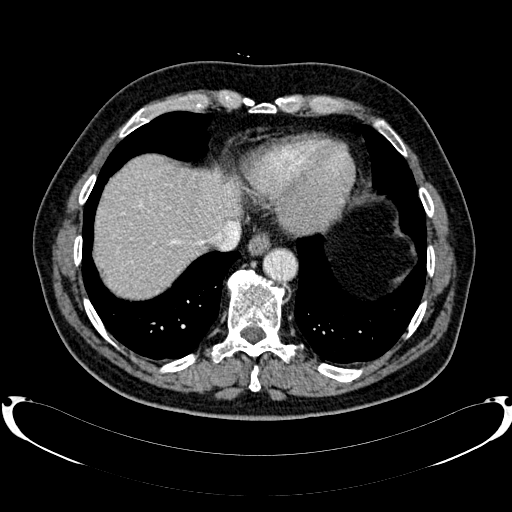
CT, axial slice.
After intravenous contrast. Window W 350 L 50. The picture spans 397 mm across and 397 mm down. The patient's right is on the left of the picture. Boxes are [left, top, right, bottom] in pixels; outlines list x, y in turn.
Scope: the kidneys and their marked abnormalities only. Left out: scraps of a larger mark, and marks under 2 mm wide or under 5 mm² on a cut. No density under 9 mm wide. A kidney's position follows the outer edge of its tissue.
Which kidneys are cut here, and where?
This slice is about 7 cm above the level of the kidneys and shows no kidney.
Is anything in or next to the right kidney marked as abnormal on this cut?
No.
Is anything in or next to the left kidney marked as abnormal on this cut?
No.